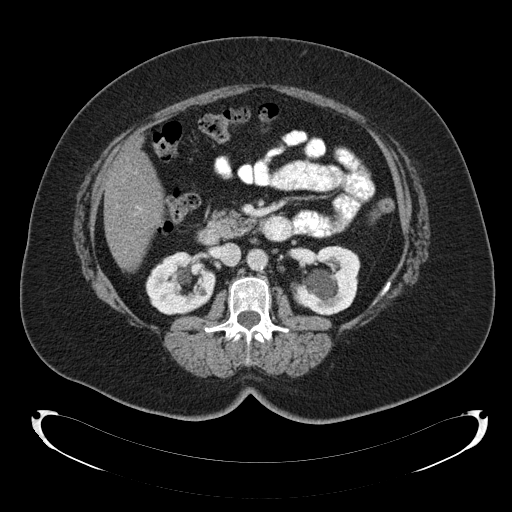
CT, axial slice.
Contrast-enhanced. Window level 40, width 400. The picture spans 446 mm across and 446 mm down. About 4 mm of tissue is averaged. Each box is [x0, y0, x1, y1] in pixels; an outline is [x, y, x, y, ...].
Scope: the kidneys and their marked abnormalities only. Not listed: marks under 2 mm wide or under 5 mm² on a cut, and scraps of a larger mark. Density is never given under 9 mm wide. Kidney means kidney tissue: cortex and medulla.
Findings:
Right kidney [145, 250, 217, 316], cut through its mid portion. Left kidney tissue: outline [333, 246, 348, 249, 356, 254, 358, 257, 359, 270, 357, 275, 356, 295, 354, 301, 347, 309, 334, 313, 333, 315, 319, 315, 318, 313, 307, 307, 304, 307, 303, 305, 297, 302, 295, 298, 294, 285, 303, 285, 307, 287, 312, 294, 315, 294, 323, 298, 328, 297, 330, 295, 333, 296, 337, 293, 339, 286, 338, 281, 336, 280, 336, 273, 340, 269, 340, 267, 335, 263, 323, 261, 319, 259, 318, 255, 321, 249]; the slice crosses its mid portion.
- Lesion of the right kidney, medial part, 8 mm, at [198, 286, 208, 297].
- Area marked in the left renal sinus, at [308, 269, 335, 298]; possibly part of the collecting system rather than a lesion; about 10 HU inside, near water density, hypodense to the adjacent parenchyma (125 HU).